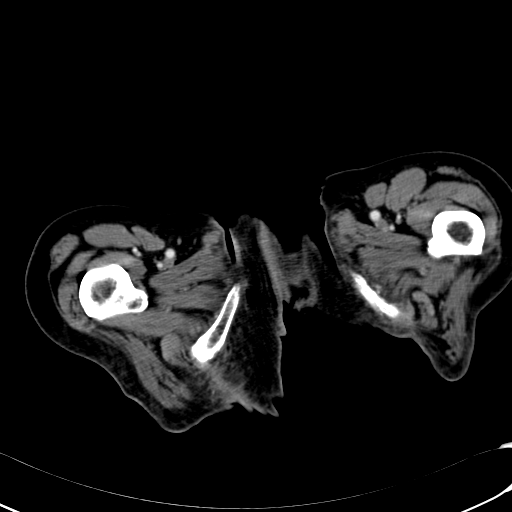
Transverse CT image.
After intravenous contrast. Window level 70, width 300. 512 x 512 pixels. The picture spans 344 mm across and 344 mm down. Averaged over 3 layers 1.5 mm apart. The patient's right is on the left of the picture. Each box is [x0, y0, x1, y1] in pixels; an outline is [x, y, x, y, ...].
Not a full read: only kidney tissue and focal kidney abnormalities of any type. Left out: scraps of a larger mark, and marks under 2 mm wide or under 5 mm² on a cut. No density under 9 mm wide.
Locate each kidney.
This slice is roughly 23 cm below the level of the kidneys and shows no kidney.
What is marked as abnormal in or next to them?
None.